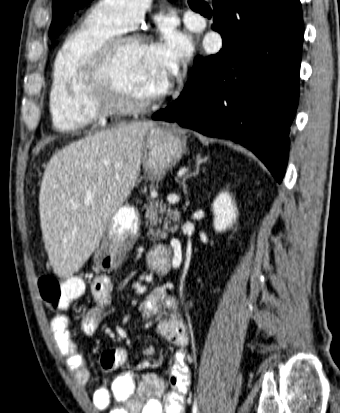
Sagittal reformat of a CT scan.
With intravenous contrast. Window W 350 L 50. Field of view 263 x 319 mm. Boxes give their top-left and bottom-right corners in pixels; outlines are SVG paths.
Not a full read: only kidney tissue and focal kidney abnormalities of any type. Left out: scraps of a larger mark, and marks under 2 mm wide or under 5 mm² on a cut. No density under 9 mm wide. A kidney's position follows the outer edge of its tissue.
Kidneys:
Left kidney tissue: outline M222 192H228L231 196L234 208L236 210V217L230 227L227 229H224L222 231H217L215 229L214 225L215 214L212 209V204L215 201V198Z.
No focal abnormality is marked in the left kidney on this image.